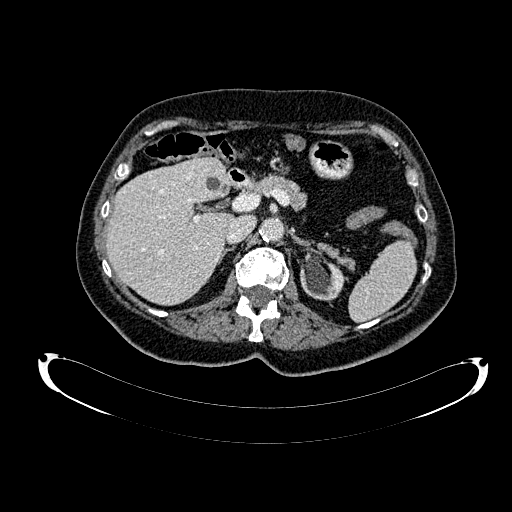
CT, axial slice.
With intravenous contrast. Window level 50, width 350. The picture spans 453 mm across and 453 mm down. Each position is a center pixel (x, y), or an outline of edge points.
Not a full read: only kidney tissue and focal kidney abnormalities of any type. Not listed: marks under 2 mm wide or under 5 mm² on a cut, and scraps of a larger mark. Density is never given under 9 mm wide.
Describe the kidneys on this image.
No right kidney on this image. Left kidney tissue: outline (329, 263) (336, 265) (340, 269) (344, 277) (344, 285) (340, 294) (334, 297) (336, 299) (332, 300) (315, 299) (308, 295) (304, 291) (301, 284) (300, 271) (302, 269) (305, 270) (306, 283) (308, 288) (311, 291) (313, 292) (328, 292) (333, 281) (333, 272) (328, 264).
No lesion is recorded in the left kidney on this cut.